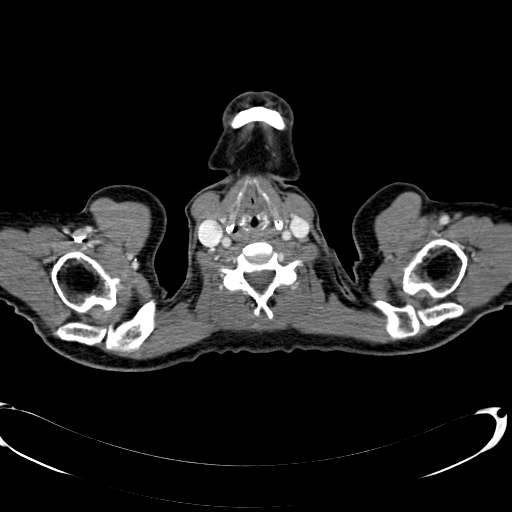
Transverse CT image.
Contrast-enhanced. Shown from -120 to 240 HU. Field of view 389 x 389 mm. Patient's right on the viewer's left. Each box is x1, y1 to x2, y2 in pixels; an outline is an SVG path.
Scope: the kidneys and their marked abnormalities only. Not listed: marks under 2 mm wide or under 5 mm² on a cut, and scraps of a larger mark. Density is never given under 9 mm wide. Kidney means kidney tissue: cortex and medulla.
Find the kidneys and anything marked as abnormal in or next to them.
No kidney is on this slice, which lies roughly 31 cm above the level of the kidney.